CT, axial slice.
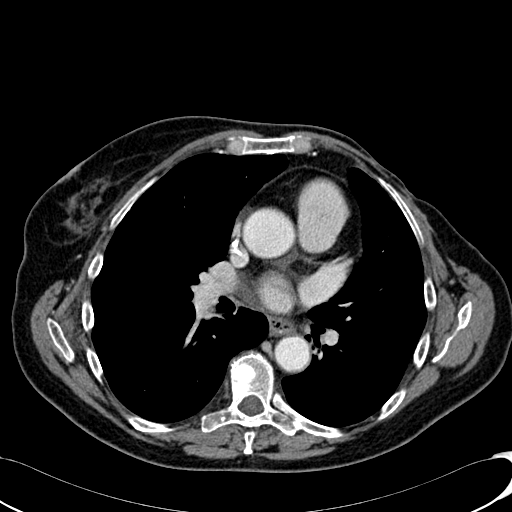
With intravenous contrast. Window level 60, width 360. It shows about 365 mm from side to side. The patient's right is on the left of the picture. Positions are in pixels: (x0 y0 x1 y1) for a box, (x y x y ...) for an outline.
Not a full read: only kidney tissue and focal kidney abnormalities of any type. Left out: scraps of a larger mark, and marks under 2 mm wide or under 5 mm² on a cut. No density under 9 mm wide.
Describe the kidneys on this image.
This slice is roughly 11 cm above the level of the kidneys and shows no kidney.